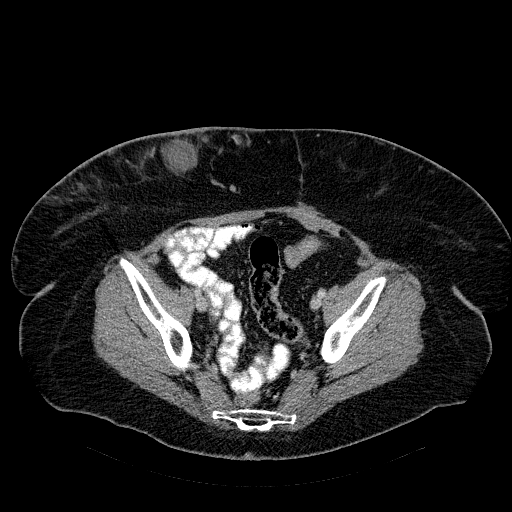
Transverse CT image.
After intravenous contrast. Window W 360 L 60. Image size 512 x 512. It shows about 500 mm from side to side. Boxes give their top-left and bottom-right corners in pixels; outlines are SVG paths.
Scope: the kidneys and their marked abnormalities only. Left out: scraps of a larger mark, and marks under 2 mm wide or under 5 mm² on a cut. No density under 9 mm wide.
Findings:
No kidney is on this slice, which lies about 15 cm below the level of the kidneys.